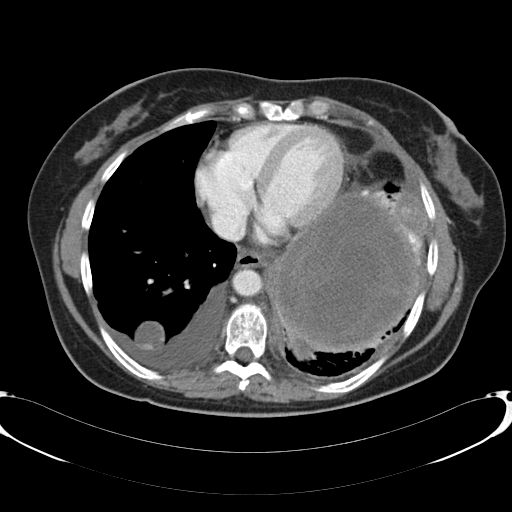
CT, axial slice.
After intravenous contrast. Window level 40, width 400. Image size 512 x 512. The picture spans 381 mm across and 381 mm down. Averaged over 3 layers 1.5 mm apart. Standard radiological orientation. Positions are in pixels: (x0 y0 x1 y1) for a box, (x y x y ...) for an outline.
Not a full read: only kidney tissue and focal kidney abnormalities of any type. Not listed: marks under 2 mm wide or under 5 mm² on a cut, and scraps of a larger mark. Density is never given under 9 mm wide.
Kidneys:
No kidney is on this slice, which lies roughly 6 cm above the level of the kidneys.